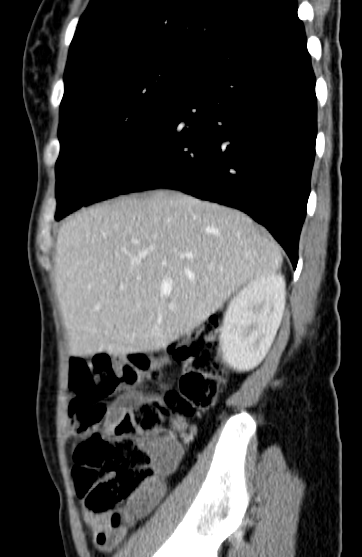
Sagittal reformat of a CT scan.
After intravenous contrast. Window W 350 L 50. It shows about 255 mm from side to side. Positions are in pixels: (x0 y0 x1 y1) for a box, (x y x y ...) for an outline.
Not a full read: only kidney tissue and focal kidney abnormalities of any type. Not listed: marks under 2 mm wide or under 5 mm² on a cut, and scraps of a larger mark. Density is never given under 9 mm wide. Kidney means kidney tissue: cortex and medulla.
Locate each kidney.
The right renal parenchyma is at (220 273 287 373).
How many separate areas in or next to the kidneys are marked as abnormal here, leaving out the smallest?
None.
No lesion is recorded in the right kidney on this cut.